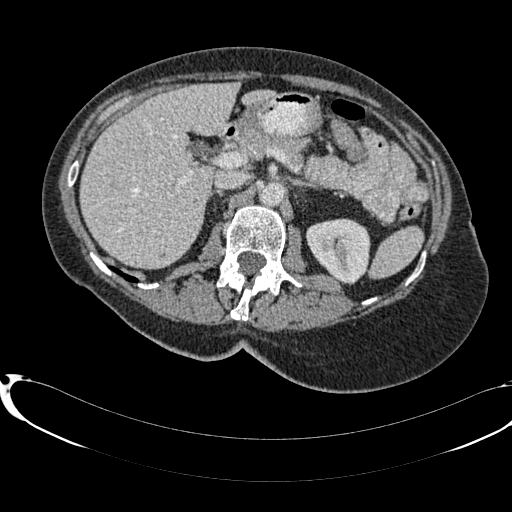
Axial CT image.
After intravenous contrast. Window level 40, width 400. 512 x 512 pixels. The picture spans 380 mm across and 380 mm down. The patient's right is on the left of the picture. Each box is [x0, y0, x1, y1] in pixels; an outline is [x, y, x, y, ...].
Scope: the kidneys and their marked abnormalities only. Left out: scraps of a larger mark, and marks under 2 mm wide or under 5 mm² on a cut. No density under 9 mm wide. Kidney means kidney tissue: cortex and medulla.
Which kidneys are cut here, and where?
The right kidney is not seen on this cut. Left kidney tissue: outline [331, 220, 353, 221, 357, 224, 364, 226, 366, 231, 368, 232, 370, 259, 368, 261, 368, 267, 366, 268, 365, 274, 361, 276, 356, 282, 345, 283, 334, 278, 319, 263, 317, 258, 311, 252, 310, 246, 307, 243, 307, 230, 310, 226, 318, 224, 319, 222]; the slice crosses its upper pole.
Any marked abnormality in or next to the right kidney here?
No.
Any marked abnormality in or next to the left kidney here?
No. No focal abnormality is marked in the left kidney on this image.